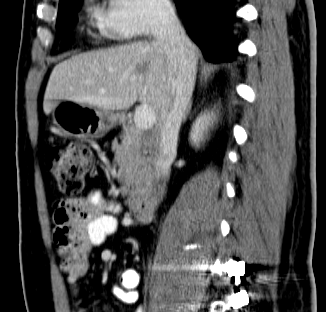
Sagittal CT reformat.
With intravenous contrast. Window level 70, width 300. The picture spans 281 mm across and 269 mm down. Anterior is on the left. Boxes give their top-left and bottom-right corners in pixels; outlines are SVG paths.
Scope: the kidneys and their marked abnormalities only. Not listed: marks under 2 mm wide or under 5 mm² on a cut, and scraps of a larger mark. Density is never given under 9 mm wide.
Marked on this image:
The right renal parenchyma is at x1=190 y1=111 x2=218 y2=148.
The right kidney shows no marked focal abnormality here.